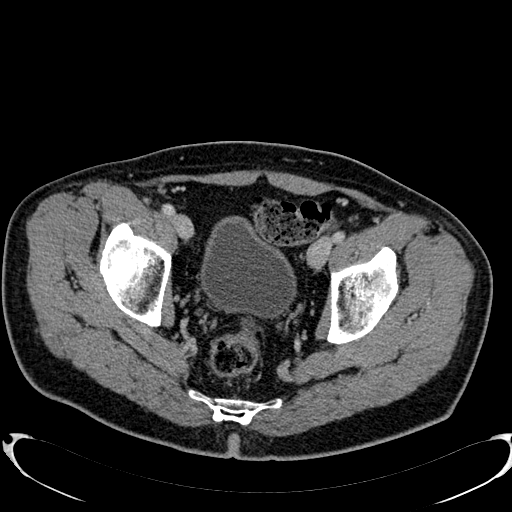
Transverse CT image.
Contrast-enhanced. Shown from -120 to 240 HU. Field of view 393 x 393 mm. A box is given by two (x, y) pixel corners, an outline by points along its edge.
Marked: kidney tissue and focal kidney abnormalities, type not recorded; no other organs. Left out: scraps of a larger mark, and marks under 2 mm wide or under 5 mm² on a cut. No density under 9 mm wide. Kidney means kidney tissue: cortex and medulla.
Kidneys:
The slice lies below the level of the kidneys, by about 14 cm; no kidney tissue is cut.